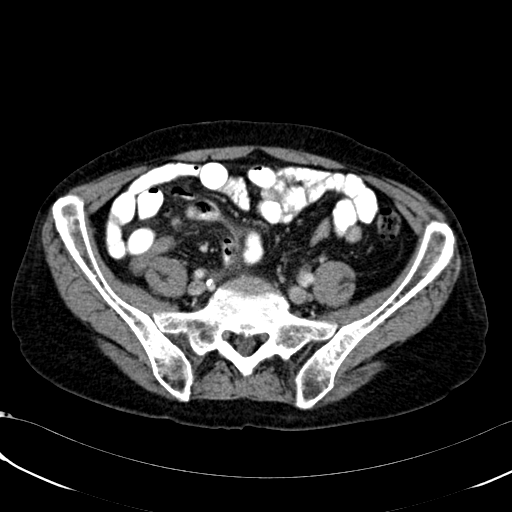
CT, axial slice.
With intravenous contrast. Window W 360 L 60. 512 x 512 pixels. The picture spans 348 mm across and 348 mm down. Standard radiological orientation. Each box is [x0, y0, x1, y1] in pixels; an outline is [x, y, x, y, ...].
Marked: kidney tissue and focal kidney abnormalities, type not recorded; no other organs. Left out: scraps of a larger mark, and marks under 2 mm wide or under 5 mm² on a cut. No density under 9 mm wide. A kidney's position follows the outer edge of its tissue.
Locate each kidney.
The slice lies below the level of the kidneys, by about 6 cm; no kidney tissue is cut.
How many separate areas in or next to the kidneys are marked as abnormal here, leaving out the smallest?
None.